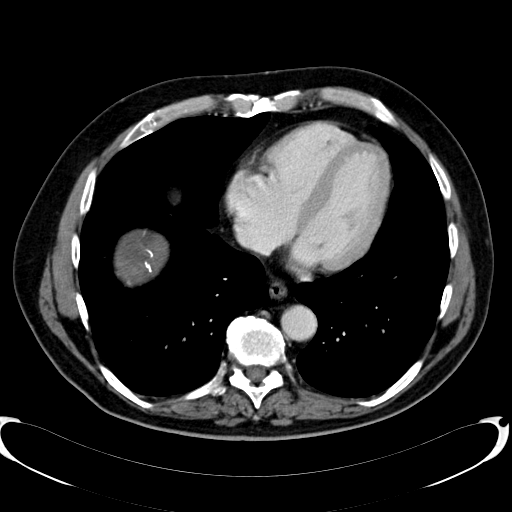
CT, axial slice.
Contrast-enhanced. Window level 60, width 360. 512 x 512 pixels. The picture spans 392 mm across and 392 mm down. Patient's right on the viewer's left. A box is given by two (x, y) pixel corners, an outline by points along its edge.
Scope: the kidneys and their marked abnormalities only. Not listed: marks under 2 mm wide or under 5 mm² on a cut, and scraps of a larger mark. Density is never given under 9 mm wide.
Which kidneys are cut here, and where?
This slice is roughly 8 cm above the level of the kidneys and shows no kidney.
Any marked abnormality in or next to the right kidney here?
No.
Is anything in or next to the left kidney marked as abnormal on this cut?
No.